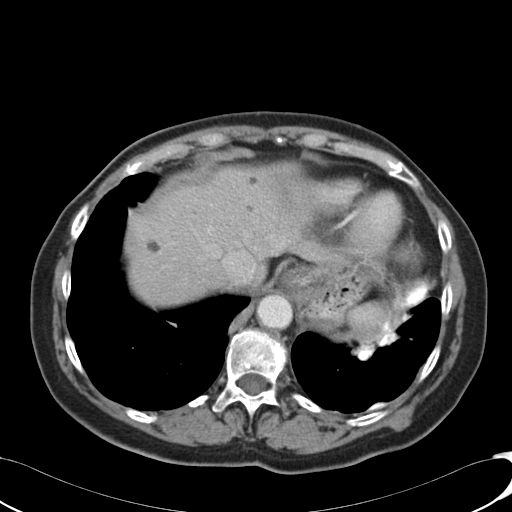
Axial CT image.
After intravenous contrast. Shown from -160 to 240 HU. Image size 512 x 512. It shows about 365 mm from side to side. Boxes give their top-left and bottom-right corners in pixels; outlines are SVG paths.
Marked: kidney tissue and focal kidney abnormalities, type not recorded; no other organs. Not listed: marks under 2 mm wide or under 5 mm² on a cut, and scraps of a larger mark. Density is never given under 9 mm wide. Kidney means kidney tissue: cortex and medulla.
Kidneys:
No kidney is on this slice, which lies less than 3 cm above the level of the kidneys.